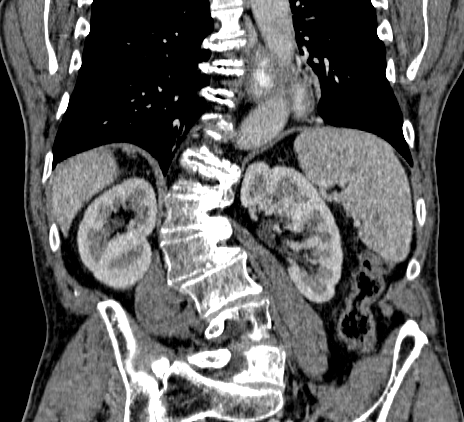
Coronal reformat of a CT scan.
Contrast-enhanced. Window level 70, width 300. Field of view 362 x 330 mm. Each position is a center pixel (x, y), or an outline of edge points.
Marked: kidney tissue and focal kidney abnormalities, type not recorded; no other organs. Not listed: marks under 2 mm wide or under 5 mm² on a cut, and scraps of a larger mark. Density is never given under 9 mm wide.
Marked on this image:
Right kidney tissue: outline (130, 179) (143, 179) (147, 181) (151, 186) (155, 194) (157, 217) (155, 226) (147, 237) (152, 252) (150, 266) (146, 273) (142, 276) (142, 278) (140, 278) (133, 286) (126, 290) (117, 290) (115, 288) (107, 286) (103, 282) (100, 282) (84, 265) (78, 250) (78, 228) (83, 218) (83, 215) (93, 200) (95, 200) (98, 196) (106, 192) (110, 188) (113, 188) (117, 184) (121, 184) (124, 181). Left kidney tissue: outline (257, 161) (261, 161) (268, 165) (272, 169) (273, 169) (274, 167) (278, 167) (280, 165) (290, 167) (291, 169) (296, 169) (311, 184) (315, 186) (318, 193) (320, 194) (326, 206) (329, 208) (331, 214) (334, 217) (335, 223) (338, 227) (341, 236) (343, 252) (342, 273) (339, 282) (335, 288) (334, 296) (330, 301) (322, 305) (317, 305) (309, 300) (299, 290) (297, 285) (290, 278) (288, 273) (288, 267) (290, 263) (297, 263) (309, 273) (315, 271) (317, 269) (319, 265) (312, 257) (311, 251) (298, 247) (298, 244) (303, 240) (307, 239) (310, 233) (310, 230) (306, 226) (305, 226) (300, 229) (299, 232) (289, 232) (285, 228) (283, 222) (279, 219) (278, 216) (273, 213) (272, 207) (275, 203) (272, 200) (266, 200) (260, 205) (260, 207) (257, 207) (255, 209) (246, 209) (240, 202) (241, 186) (247, 172) (247, 168).
No focal abnormality is marked in either kidney on this image.